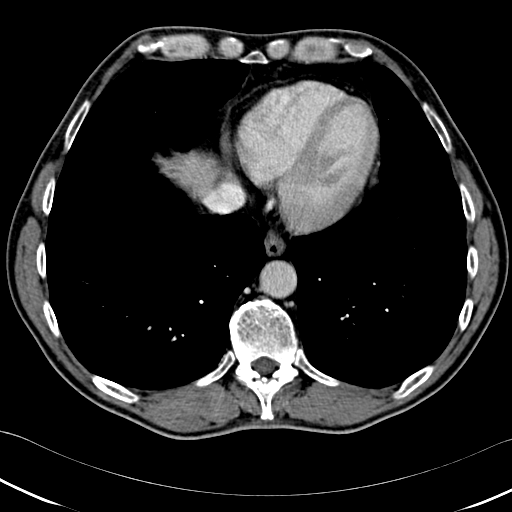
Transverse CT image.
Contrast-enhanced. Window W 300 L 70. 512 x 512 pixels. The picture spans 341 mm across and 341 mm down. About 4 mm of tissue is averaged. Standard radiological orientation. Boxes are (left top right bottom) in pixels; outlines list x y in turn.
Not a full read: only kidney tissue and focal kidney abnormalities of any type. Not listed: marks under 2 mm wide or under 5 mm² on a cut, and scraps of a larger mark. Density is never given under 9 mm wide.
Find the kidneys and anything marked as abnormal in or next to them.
No kidney is on this slice, which lies roughly 4 cm above the level of the kidneys.